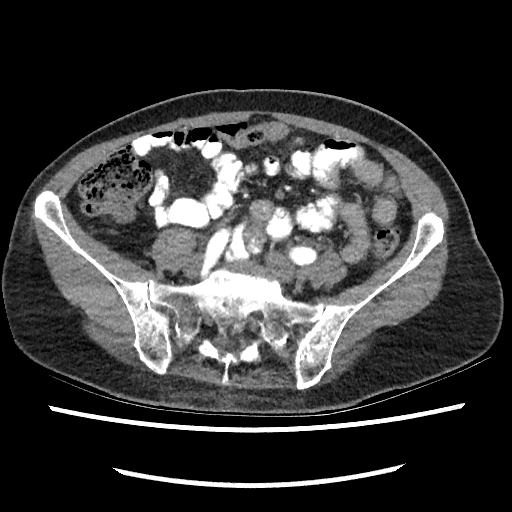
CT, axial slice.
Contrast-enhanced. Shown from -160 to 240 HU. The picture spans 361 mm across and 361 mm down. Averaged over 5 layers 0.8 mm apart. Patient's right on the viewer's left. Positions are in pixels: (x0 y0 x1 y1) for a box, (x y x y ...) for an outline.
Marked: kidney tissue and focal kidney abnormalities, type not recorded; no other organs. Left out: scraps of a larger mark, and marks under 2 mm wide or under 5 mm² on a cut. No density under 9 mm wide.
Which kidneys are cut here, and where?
No kidney is on this slice, which lies about 3 cm below the level of the kidneys.
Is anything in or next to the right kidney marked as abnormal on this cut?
No.
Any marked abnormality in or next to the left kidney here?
No.